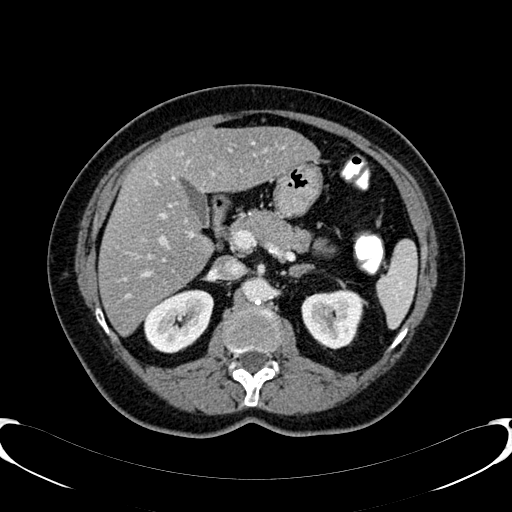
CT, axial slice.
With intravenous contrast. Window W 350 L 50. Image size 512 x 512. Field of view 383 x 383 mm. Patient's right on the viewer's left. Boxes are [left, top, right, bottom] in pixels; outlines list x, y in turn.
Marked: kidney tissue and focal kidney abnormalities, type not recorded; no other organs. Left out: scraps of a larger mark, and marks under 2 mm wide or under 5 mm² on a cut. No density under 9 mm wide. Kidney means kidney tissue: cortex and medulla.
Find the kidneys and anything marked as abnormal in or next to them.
Right kidney tissue: [142, 288, 216, 355], at the level of its upper pole. The left renal parenchyma is at [300, 289, 365, 350], cut through its upper pole.
No focal abnormality is marked in either kidney on this image.